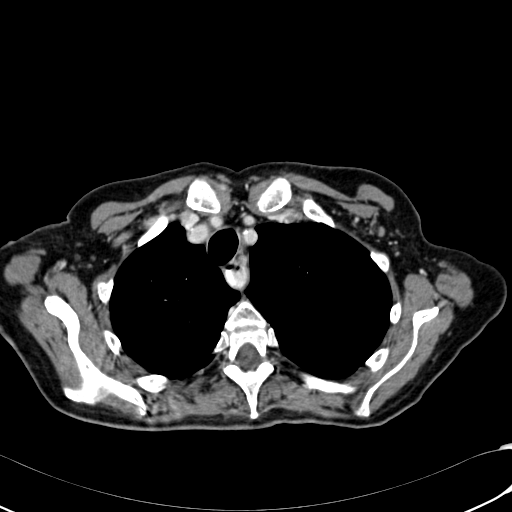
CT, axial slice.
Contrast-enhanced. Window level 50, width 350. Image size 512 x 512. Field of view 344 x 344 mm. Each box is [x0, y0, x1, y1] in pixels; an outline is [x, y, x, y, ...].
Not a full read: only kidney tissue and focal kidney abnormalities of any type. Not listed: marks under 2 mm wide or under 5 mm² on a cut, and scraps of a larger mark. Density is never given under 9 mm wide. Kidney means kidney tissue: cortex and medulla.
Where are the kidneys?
This slice is about 19 cm above the level of the kidneys and shows no kidney.
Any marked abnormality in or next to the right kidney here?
No.
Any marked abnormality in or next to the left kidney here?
No.